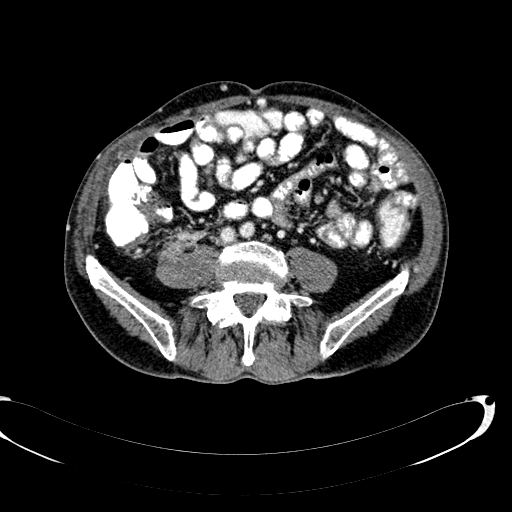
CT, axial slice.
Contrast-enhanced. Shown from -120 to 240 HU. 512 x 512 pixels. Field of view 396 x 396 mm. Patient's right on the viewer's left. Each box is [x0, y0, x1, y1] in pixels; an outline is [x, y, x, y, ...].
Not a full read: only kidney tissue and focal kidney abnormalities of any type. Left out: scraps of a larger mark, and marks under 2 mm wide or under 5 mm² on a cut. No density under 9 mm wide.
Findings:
This slice is about 3 cm below the level of the kidney and shows no kidney.